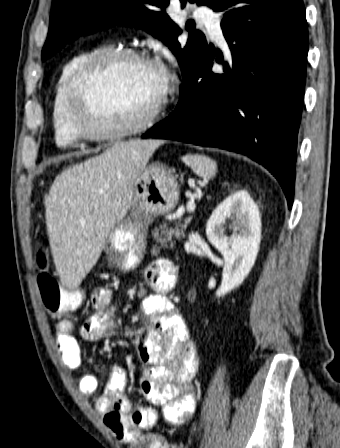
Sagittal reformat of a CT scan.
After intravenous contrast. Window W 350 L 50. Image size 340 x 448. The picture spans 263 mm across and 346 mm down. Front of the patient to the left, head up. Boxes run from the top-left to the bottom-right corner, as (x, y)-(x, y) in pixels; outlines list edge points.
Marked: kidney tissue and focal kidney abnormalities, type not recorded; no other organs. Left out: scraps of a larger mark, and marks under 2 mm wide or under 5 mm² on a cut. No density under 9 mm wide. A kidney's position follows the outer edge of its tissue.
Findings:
Left kidney tissue: (204, 186)-(264, 301).
No focal abnormality is marked in the left kidney on this image.